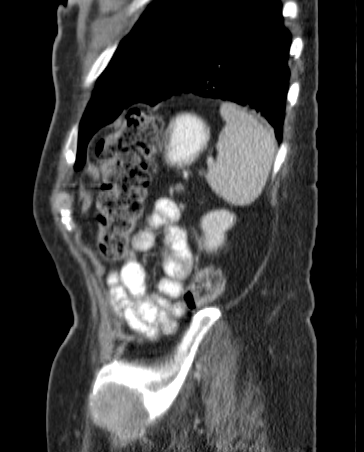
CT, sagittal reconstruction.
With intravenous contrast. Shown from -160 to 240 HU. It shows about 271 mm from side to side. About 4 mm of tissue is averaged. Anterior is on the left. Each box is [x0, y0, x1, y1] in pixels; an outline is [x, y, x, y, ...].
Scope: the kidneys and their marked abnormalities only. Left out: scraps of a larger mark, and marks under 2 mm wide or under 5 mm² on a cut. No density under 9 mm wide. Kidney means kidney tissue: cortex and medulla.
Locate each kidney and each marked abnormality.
Left kidney [200, 208, 238, 254].
No abnormality is recorded in the left kidney on this cut.